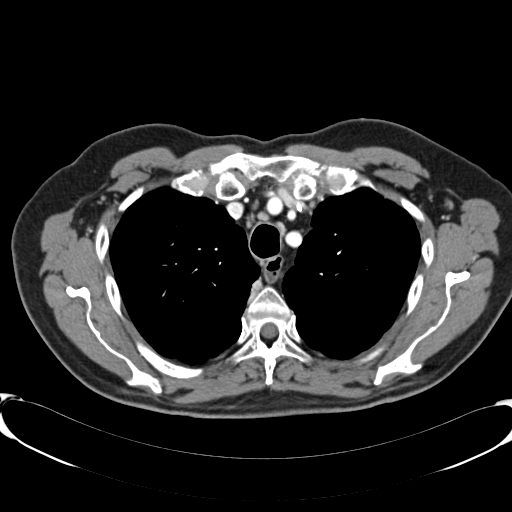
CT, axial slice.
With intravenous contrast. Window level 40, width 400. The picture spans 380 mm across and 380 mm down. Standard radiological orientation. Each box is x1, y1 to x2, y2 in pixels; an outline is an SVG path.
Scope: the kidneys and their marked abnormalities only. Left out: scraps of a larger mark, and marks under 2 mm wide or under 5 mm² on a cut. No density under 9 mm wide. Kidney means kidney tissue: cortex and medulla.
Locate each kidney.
The slice lies above the level of the kidneys, by roughly 25 cm; no kidney tissue is cut.
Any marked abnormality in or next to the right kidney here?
No.
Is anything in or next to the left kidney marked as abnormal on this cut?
No.